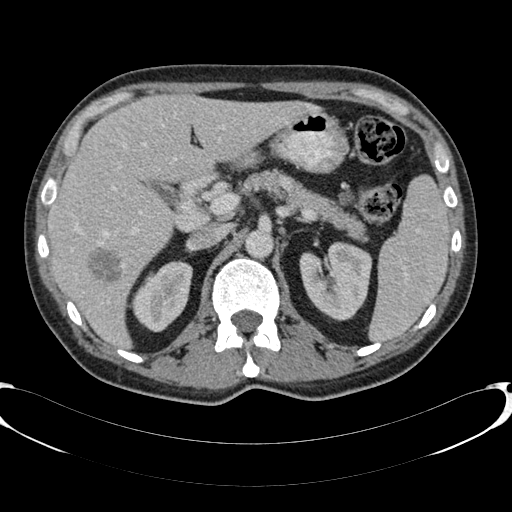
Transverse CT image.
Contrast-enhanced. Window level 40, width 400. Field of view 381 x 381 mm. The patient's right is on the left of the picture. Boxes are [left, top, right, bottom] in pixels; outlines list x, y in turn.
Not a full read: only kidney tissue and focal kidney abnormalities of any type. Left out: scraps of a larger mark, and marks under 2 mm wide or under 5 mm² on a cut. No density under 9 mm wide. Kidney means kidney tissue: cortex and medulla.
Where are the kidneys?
Right kidney [132, 260, 194, 334], at the level of its upper pole. Left kidney tissue: [298, 241, 373, 322].
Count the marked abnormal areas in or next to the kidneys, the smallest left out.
None.
No focal abnormality is marked in either kidney on this image.